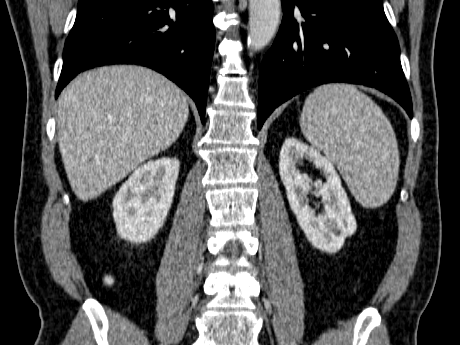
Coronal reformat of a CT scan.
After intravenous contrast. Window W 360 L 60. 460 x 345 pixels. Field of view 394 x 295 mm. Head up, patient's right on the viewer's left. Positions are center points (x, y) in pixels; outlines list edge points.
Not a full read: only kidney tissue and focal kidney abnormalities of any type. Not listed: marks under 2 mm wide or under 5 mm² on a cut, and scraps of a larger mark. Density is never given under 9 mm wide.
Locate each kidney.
Right kidney tissue: outline (164, 157) (175, 158) (180, 171) (175, 182) (175, 191) (168, 216) (161, 224) (159, 230) (156, 233) (152, 233) (145, 242) (131, 242) (129, 240) (126, 240) (117, 230) (114, 221) (113, 202) (115, 199) (115, 195) (119, 192) (121, 186) (142, 165) (148, 161) (154, 161). Left kidney tissue: outline (288, 137) (296, 137) (307, 146) (313, 149) (317, 149) (331, 163) (335, 170) (335, 173) (339, 179) (338, 180) (340, 185) (347, 195) (350, 209) (356, 221) (356, 229) (352, 233) (352, 235) (347, 239) (346, 242) (336, 251) (327, 251) (325, 249) (321, 249) (313, 245) (305, 235) (298, 218) (290, 207) (290, 204) (286, 196) (286, 185) (285, 182) (281, 180) (280, 174) (281, 149) (283, 148) (283, 144).
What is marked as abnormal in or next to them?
7 x 6 mm focal abnormality of the left kidney, lateral lower third, at center (338, 233).
No focal abnormality is marked in the right kidney on this image.